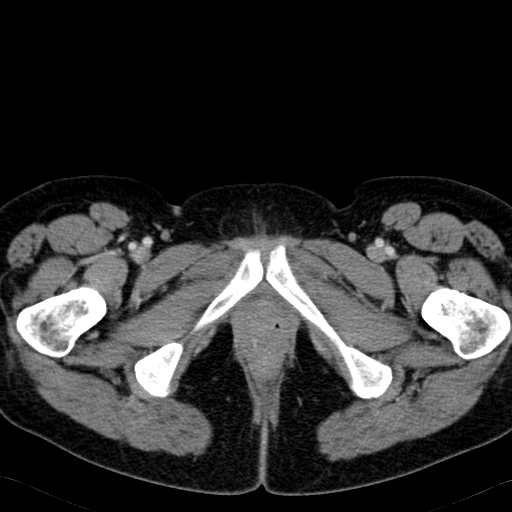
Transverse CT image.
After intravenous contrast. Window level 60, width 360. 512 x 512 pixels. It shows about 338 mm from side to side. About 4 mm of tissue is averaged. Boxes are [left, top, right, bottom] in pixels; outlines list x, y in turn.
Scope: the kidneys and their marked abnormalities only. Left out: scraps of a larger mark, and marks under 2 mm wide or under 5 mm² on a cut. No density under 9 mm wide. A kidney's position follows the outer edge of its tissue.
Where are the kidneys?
No kidney is on this slice, which lies about 21 cm below the level of the kidneys.
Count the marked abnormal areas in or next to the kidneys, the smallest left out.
None.